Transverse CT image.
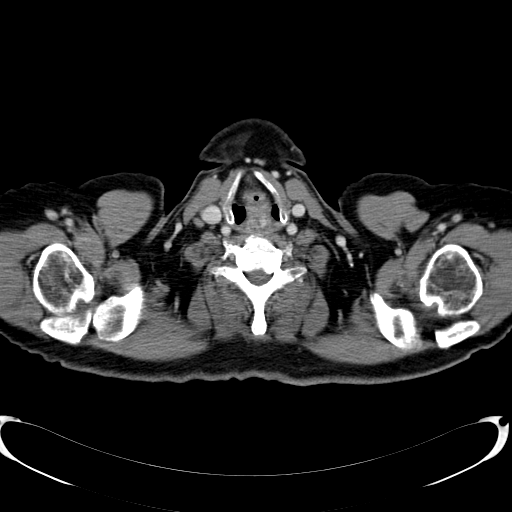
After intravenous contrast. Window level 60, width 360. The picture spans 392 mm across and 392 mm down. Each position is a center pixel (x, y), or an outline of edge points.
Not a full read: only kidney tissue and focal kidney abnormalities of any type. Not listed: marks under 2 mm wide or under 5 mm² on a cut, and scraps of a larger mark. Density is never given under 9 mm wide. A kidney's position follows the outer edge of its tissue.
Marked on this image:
No kidney is on this slice, which lies roughly 29 cm above the level of the kidneys.